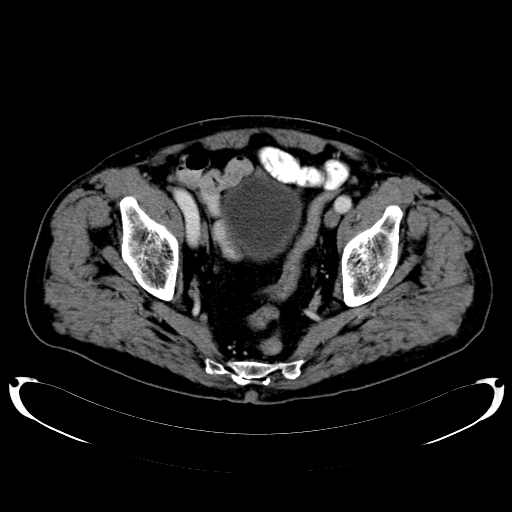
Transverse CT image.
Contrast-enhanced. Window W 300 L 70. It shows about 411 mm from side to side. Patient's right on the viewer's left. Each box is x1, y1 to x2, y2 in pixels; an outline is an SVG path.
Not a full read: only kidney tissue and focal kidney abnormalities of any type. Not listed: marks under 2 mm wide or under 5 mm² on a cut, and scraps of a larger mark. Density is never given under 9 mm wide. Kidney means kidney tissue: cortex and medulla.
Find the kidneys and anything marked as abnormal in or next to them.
The slice lies below the level of the kidneys, by roughly 11 cm; no kidney tissue is cut.